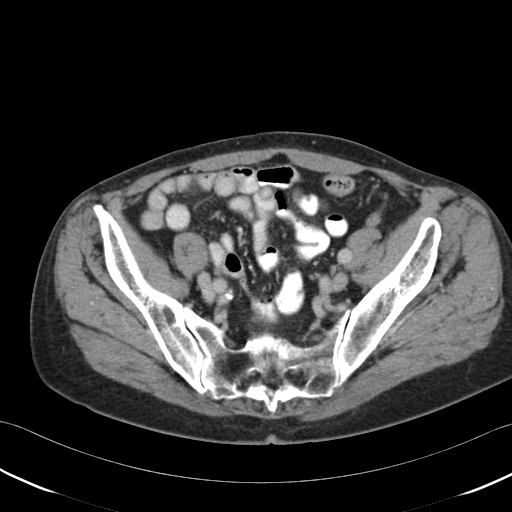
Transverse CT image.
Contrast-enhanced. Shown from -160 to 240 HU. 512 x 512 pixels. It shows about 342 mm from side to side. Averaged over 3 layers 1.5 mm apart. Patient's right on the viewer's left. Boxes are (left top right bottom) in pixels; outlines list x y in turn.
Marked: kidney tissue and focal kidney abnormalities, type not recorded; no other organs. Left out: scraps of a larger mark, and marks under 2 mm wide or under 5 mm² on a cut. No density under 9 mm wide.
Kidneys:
The slice lies below the level of the kidneys, by about 8 cm; no kidney tissue is cut.